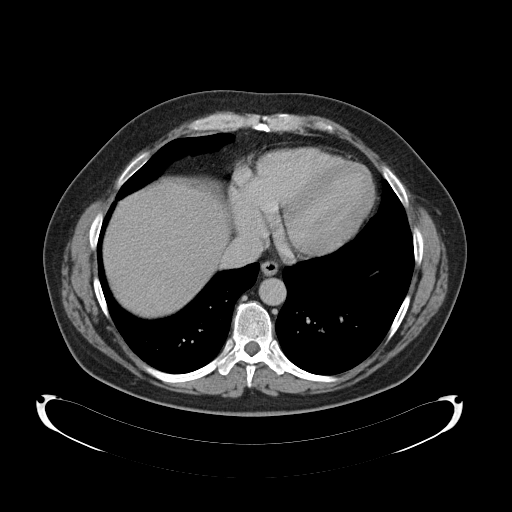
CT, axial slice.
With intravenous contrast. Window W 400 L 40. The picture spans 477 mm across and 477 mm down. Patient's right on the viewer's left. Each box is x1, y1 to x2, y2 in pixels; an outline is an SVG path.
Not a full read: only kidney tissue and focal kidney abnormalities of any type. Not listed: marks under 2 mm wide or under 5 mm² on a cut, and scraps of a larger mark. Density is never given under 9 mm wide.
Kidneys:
The slice lies above the level of the kidneys, by about 8 cm; no kidney tissue is cut.